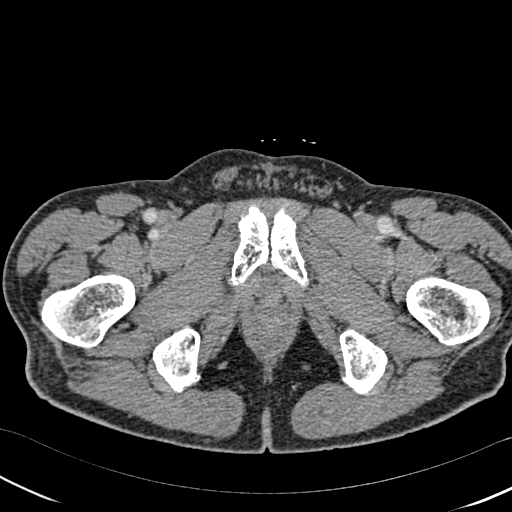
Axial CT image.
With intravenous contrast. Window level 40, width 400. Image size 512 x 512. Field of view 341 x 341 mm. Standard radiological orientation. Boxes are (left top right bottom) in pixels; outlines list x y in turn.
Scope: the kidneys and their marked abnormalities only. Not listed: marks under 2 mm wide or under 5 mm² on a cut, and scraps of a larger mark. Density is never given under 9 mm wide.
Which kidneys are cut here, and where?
No kidney is on this slice, which lies roughly 22 cm below the level of the kidneys.
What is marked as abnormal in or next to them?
None.